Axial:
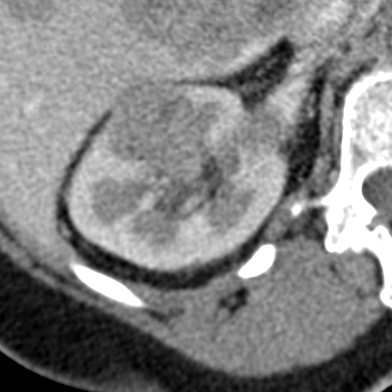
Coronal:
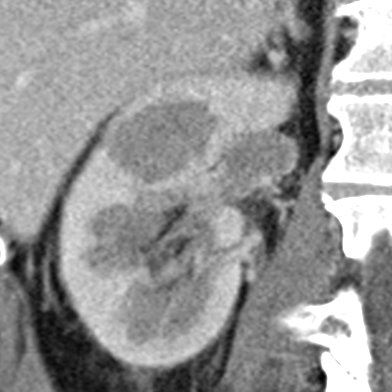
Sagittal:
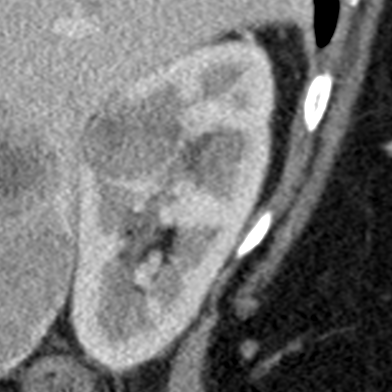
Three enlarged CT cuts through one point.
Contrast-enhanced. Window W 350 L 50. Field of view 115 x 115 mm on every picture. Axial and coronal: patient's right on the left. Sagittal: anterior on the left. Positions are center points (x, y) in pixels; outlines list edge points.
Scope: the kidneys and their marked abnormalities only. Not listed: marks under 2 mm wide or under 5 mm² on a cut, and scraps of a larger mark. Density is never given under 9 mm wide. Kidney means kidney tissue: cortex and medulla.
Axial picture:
Right kidney tissue: outline (183, 84) (194, 84) (210, 87) (220, 92) (227, 92) (242, 100) (250, 109) (276, 115) (281, 120) (283, 128) (284, 169) (266, 216) (240, 246) (232, 251) (216, 254) (204, 263) (183, 269) (146, 269) (140, 266) (138, 262) (127, 261) (126, 257) (121, 256) (117, 252) (90, 242) (70, 213) (69, 197) (80, 166) (90, 153) (102, 130) (112, 120) (115, 121) (115, 151) (119, 158) (142, 171) (160, 177) (183, 174) (189, 197) (194, 203) (225, 203) (231, 194) (232, 174) (224, 168) (218, 168) (211, 164) (204, 168) (200, 167) (205, 151) (206, 138) (212, 124) (212, 118) (206, 110) (194, 107) (170, 89) (171, 85).
| Finding and side | Description | Size on this cut | Attenuation | Position |
|---|---|---|---|---|
| lesion, right kidney | anterior part | 31 x 29 mm | average density 65 HU, lower than the kidney tissue beside it (about 100 HU) | center (163, 132) |
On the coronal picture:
Right kidney tissue: outline (258, 74) (280, 75) (289, 80) (291, 84) (285, 121) (279, 130) (284, 142) (286, 161) (283, 171) (269, 172) (263, 178) (251, 229) (252, 253) (245, 266) (232, 311) (214, 341) (194, 360) (179, 368) (151, 375) (139, 374) (107, 352) (95, 340) (77, 312) (72, 297) (67, 290) (59, 257) (60, 230) (66, 206) (81, 184) (81, 170) (94, 155) (110, 122) (147, 90) (156, 84) (166, 81) (200, 80) (223, 78) (230, 75).
| Finding and side | Description | Size on this cut | Attenuation | Position |
|---|---|---|---|---|
| lesion, right kidney | lateral part | 31 x 22 mm | - | center (163, 139) |
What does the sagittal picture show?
Right kidney tissue: outline (241, 40) (250, 41) (261, 50) (269, 60) (272, 73) (269, 160) (254, 208) (229, 255) (228, 264) (210, 291) (197, 316) (163, 355) (127, 374) (120, 376) (107, 375) (93, 366) (84, 354) (74, 329) (72, 317) (74, 282) (79, 269) (79, 226) (82, 216) (82, 172) (84, 163) (88, 161) (100, 174) (121, 178) (136, 177) (150, 172) (168, 171) (170, 169) (170, 154) (178, 135) (177, 128) (161, 114) (151, 100) (139, 99) (114, 102) (114, 97) (130, 82) (161, 66) (176, 62) (201, 49) (228, 41).
| Finding and side | Description | Size on this cut | Attenuation | Position |
|---|---|---|---|---|
| lesion, right kidney | anterior part | 28 x 24 mm | - | center (131, 138) |
The lesion at center (163, 132) (axial), center (163, 139) (coronal) and center (131, 138) (sagittal) is one and the same: right kidney, anterior middle third, 30 mm wide, 28 mm deep and 25 mm tall on these cuts.